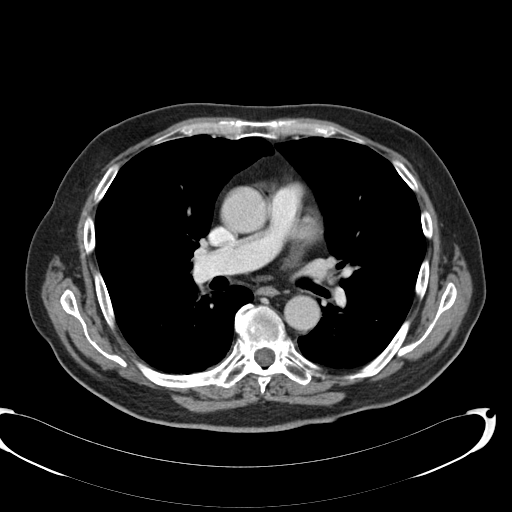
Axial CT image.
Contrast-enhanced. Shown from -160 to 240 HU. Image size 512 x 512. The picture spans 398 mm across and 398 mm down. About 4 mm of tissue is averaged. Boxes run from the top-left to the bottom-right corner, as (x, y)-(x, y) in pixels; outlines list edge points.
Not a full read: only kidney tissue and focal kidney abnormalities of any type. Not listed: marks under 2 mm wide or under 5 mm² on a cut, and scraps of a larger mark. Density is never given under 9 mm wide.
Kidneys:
This slice is roughly 14 cm above the level of the kidneys and shows no kidney.